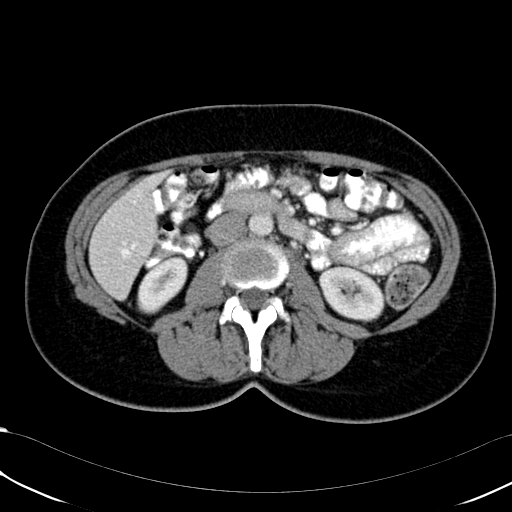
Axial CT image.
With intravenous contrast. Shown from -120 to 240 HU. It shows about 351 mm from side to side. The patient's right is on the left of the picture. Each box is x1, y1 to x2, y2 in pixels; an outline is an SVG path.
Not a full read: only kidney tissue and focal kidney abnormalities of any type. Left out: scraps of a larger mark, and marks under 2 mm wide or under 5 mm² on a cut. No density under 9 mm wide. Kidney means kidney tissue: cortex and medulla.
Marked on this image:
Right kidney tissue: outline M171 258H181L183 261L187 263V277L185 278L184 284L182 285L178 293H176L159 311H143L140 308L139 303V289L144 276L155 265L161 264L163 261L170 260Z, at the level of its lower third. Left kidney tissue: outline M333 267L354 268L355 270L366 274L370 279H372L376 283V285L381 289L382 295L384 296V308L382 309V312L378 317L369 319L368 321H363L362 319L344 317L343 315L338 314L335 311L333 307L328 303V301L325 299L324 291L322 290L321 284L319 283V277L321 276V274L328 268Z, at the level of its lower third.
No focal lesion is recorded in either kidney on this cut.